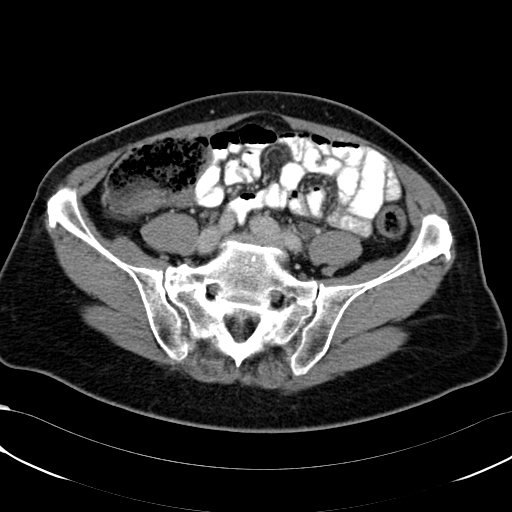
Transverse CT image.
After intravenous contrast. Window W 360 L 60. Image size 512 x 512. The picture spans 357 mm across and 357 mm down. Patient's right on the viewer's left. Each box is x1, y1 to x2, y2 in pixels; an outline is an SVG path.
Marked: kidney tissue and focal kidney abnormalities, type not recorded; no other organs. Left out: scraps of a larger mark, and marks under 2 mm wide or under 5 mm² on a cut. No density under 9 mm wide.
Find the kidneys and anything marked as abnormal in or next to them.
The slice lies below the level of the kidneys, by about 3 cm; no kidney tissue is cut.